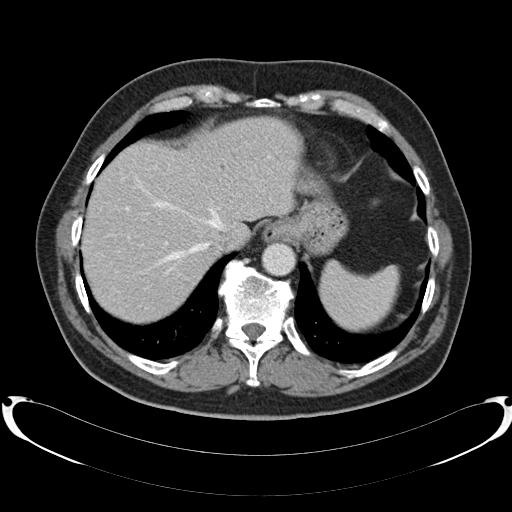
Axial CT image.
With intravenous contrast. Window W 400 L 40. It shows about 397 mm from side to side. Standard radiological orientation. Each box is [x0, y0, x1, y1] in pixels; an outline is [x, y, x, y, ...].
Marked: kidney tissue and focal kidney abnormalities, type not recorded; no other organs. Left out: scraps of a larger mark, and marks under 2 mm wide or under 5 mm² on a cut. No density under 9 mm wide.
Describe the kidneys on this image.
The slice lies above the level of the kidneys, by about 6 cm; no kidney tissue is cut.